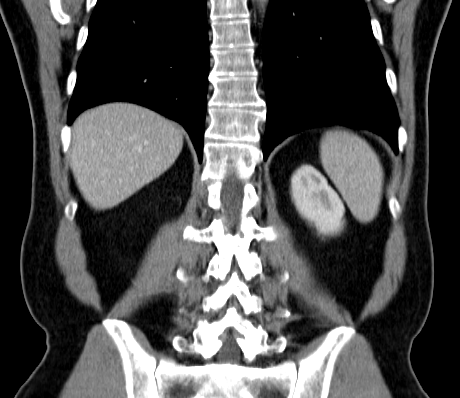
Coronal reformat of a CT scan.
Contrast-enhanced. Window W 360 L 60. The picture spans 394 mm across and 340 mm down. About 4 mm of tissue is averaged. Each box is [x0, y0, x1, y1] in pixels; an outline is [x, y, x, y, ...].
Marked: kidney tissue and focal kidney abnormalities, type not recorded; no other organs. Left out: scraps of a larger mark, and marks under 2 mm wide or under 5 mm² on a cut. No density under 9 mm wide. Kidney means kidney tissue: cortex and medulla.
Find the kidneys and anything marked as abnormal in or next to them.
The right kidney is not seen on this cut. Left kidney [289, 161, 347, 235].
The left kidney shows no marked abnormality here.